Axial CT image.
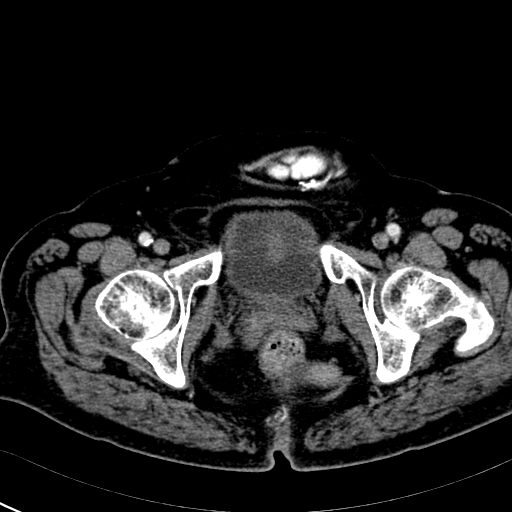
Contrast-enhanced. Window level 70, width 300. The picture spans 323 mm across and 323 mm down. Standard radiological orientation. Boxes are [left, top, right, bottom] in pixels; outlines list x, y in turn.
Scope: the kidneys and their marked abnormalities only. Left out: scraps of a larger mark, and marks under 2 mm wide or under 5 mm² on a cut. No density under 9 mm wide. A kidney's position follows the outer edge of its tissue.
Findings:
This slice is about 17 cm below the level of the kidneys and shows no kidney.